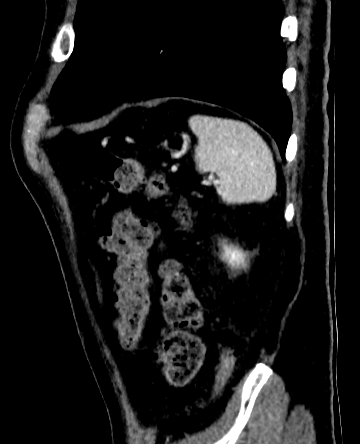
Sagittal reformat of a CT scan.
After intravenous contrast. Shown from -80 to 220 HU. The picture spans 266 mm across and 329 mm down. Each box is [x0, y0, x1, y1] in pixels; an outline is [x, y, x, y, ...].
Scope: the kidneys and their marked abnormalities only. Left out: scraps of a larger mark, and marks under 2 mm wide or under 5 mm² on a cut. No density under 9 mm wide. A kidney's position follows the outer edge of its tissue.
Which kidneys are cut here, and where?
Left kidney tissue: outline [224, 244, 235, 246, 243, 251, 246, 255, 246, 265, 243, 267, 229, 265, 224, 259, 222, 254].
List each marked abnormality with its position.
No focal abnormality is marked in the left kidney on this image.